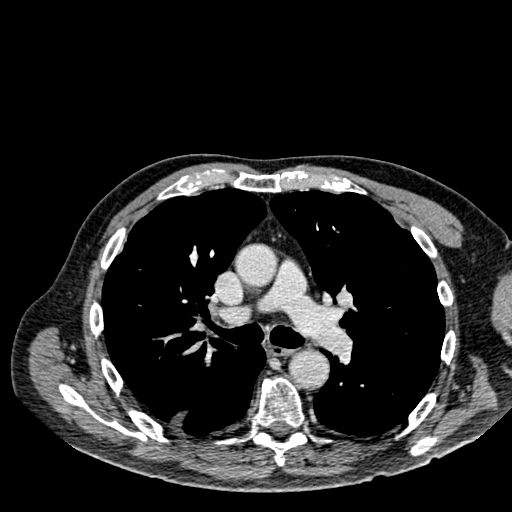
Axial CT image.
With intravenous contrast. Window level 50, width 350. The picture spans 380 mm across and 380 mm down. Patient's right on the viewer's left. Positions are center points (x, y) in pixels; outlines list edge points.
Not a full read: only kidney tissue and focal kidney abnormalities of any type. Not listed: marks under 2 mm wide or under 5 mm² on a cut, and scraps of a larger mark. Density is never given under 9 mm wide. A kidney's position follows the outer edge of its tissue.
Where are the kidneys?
This slice is roughly 16 cm above the level of the kidney and shows no kidney.
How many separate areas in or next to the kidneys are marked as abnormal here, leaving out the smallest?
None.